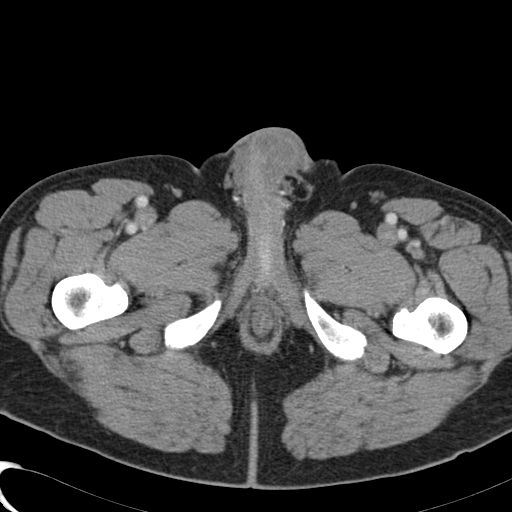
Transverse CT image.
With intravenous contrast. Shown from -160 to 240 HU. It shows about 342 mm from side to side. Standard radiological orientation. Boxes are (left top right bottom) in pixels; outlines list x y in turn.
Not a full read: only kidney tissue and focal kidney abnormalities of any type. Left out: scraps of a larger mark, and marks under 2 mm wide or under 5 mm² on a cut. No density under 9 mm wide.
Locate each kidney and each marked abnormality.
No kidney is on this slice, which lies about 21 cm below the level of the kidneys.